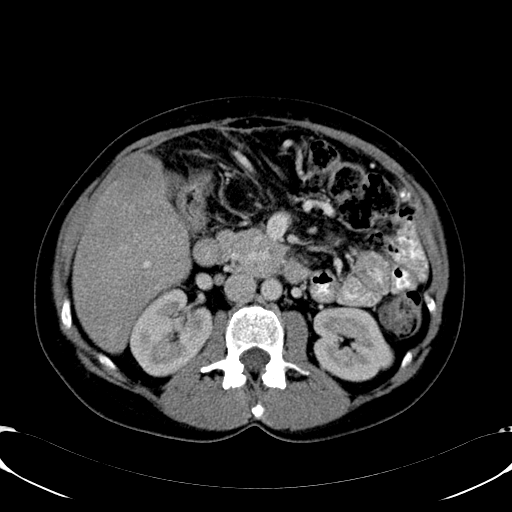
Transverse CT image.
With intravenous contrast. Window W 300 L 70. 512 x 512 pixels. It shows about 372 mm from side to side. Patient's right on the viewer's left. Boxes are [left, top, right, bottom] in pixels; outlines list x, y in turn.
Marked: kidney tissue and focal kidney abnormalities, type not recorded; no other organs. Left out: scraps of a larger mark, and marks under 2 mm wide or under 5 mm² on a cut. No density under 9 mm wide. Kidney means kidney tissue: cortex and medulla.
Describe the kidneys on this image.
Right kidney tissue: [128, 287, 215, 379], cut through its middle third. Left kidney [312, 306, 395, 382], cut through its lower third.
No focal abnormality is marked in either kidney on this image.